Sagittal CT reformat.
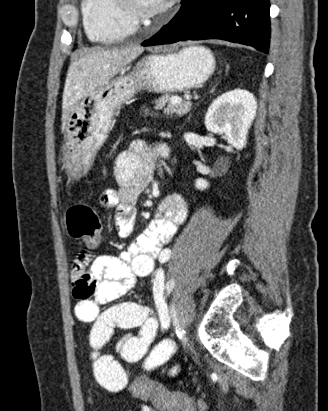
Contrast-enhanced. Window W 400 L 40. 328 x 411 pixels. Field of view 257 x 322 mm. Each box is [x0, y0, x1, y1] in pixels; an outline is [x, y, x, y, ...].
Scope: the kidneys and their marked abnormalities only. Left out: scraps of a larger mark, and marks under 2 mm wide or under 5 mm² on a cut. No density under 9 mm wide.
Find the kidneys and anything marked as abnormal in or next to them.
Left kidney tissue: in two parts, [193, 177, 210, 190] and outline [236, 89, 244, 89, 249, 92, 254, 98, 257, 99, 256, 111, 253, 114, 253, 122, 248, 133, 248, 139, 243, 148, 232, 147, 231, 143, 221, 132, 212, 132, 206, 126, 206, 115, 211, 109, 212, 104, 216, 99, 229, 91].
The left kidney shows no marked focal lesion here.